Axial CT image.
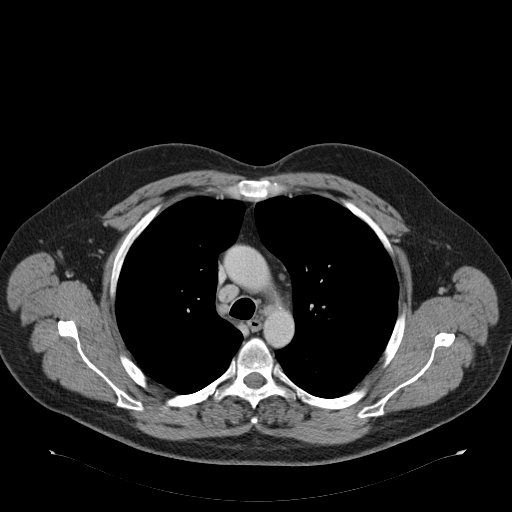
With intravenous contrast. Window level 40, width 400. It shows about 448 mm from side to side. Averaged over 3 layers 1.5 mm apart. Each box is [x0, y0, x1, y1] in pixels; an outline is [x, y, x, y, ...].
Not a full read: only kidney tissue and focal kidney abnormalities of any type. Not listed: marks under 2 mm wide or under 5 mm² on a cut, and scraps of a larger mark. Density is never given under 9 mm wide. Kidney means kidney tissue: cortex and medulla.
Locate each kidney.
This slice is about 20 cm above the level of the kidneys and shows no kidney.
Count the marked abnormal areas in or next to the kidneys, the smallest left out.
None.